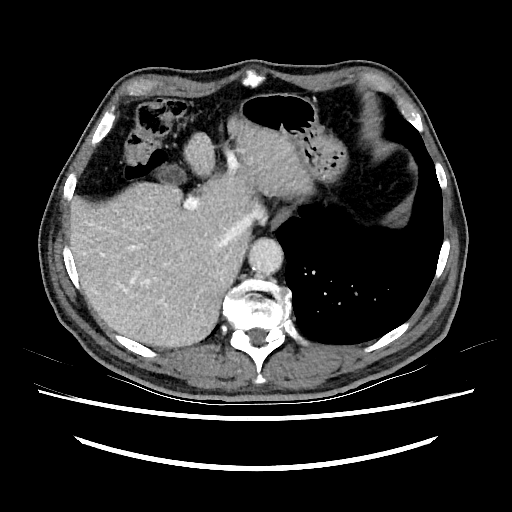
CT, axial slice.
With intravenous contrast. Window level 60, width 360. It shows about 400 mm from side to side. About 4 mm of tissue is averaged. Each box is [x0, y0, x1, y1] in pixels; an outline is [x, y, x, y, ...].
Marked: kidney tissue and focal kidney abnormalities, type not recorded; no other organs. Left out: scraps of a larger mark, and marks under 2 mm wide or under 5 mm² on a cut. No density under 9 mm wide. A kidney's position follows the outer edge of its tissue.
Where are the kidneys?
This slice is about 3 cm above the level of the kidneys and shows no kidney.
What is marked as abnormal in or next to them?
None.